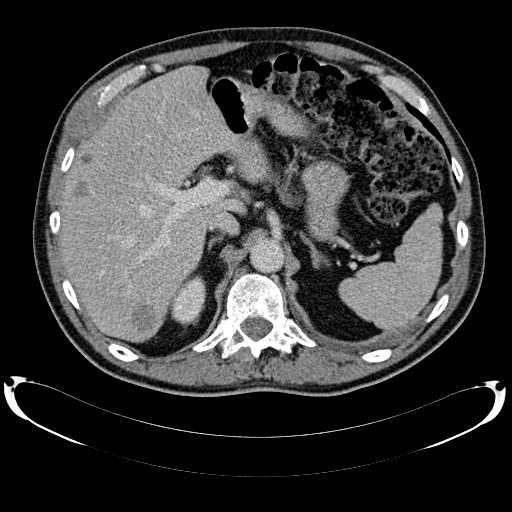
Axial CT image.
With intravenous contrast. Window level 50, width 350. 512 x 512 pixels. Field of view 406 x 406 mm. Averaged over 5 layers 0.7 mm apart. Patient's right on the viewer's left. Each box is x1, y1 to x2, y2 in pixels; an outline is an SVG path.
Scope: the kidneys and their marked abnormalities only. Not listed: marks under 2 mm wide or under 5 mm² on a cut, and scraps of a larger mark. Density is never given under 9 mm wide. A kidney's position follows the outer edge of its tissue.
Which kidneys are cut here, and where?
Right kidney x1=170 y1=274 x2=208 y2=327; the slice crosses its upper pole. This cut lies at the very end of the left kidney.
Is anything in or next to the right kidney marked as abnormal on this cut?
No. No focal abnormality is recorded in the right kidney on this cut.
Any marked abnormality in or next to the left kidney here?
No.